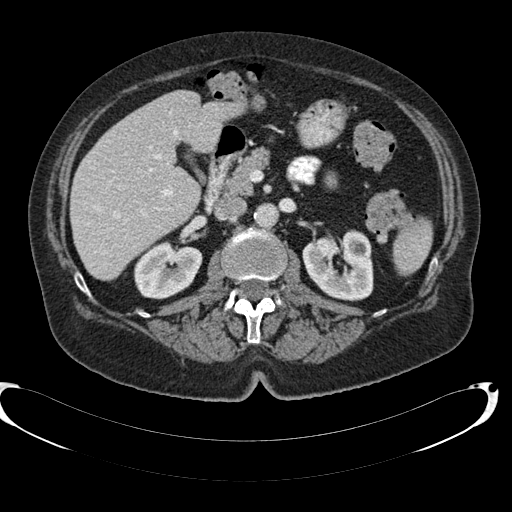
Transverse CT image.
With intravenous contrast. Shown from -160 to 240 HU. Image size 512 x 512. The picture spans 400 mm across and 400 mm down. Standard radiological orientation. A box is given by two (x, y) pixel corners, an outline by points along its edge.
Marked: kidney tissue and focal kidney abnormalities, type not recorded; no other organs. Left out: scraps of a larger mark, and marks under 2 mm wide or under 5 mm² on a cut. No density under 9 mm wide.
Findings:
Right kidney (132, 240)-(205, 300), cut through its upper pole. Left kidney tissue: (300, 228)-(376, 302).
10 x 10 mm abnormality of the left kidney, anterolateral part, at (353, 241)-(367, 255); attenuation near 10 HU, close to water in density.
No abnormality is recorded in the right kidney on this cut.